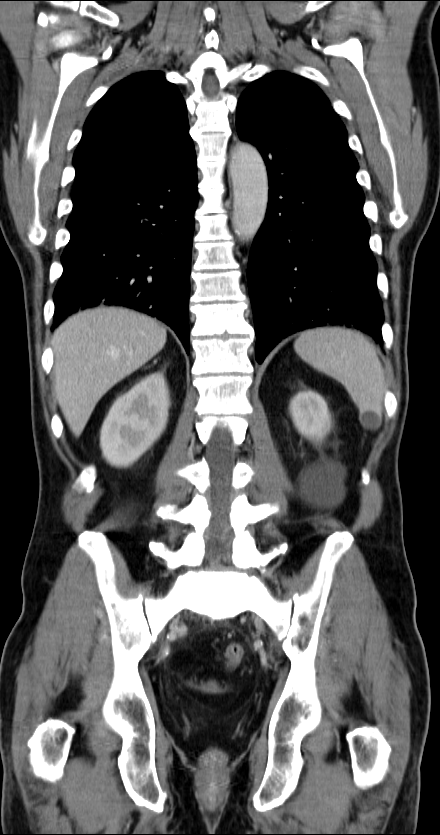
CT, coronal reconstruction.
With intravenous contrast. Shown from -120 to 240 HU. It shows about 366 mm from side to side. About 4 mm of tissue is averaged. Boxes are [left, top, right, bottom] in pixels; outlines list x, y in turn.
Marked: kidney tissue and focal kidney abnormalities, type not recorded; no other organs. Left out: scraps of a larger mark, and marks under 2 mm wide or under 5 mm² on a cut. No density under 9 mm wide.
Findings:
Right kidney tissue: outline [155, 373, 161, 373, 166, 377, 172, 401, 168, 413, 168, 422, 166, 428, 162, 436, 155, 444, 138, 458, 133, 464, 127, 467, 112, 466, 107, 462, 102, 452, 100, 443, 100, 434, 106, 416, 114, 402, 119, 397, 133, 385]. Left kidney tissue: outline [303, 390, 317, 391, 324, 397, 328, 404, 328, 410, 330, 415, 329, 430, 327, 435, 320, 440, 313, 440, 305, 436, 293, 423, 293, 418, 289, 404, 291, 399, 297, 393].
The left kidney has a focal abnormality of 47 x 42 mm, outline [323, 458, 339, 458, 341, 459, 346, 468, 345, 495, 343, 501, 339, 507, 332, 510, 319, 510, 309, 506, 303, 500, 303, 498, 298, 492, 297, 480, 301, 474, 302, 469, 314, 461]; on this cut it lies apart from the kidney tissue, which it reaches on other slices; attenuation near 5 HU, near water density.
No focal abnormality is marked in the right kidney on this image.